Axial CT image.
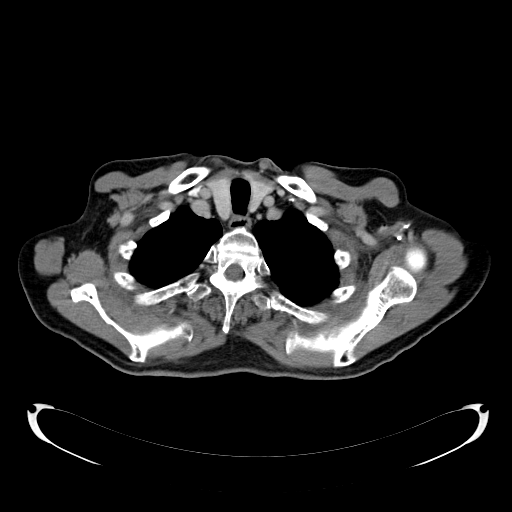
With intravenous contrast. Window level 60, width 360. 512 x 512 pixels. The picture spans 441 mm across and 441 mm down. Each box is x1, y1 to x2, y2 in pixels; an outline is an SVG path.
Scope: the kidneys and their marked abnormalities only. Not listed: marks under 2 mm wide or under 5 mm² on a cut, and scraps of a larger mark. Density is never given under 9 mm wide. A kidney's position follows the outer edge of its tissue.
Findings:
The slice lies above the level of the kidneys, by about 24 cm; no kidney tissue is cut.